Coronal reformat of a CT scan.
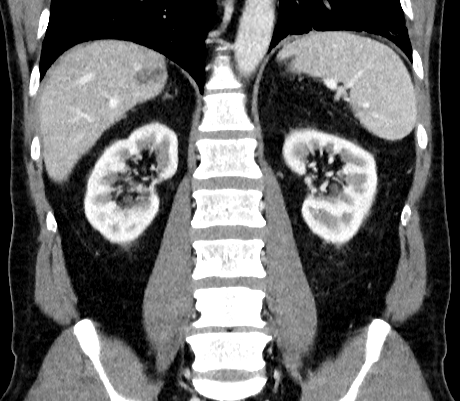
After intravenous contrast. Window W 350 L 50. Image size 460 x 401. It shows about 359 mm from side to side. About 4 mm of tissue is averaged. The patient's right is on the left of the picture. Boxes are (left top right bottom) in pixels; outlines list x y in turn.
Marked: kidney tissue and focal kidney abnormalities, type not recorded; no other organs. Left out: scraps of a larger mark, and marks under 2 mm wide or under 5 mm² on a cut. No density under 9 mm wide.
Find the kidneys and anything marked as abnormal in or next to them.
Right kidney (82 121 180 246). Left kidney tissue: (281 127 379 246).
No focal abnormality is marked in either kidney on this image.